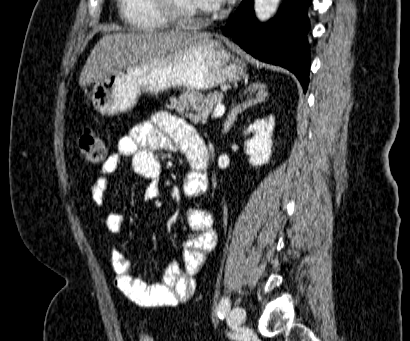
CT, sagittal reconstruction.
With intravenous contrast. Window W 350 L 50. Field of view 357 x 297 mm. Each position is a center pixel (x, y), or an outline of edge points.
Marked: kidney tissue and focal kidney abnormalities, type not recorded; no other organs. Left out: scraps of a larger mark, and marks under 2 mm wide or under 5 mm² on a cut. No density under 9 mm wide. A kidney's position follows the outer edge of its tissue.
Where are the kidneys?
Left kidney tissue: outline (272, 115) (274, 117) (274, 129) (271, 158) (268, 162) (263, 165) (251, 165) (248, 156) (244, 151) (244, 145) (246, 141) (254, 135) (254, 132) (252, 131) (247, 134) (246, 131) (250, 124) (253, 122) (259, 121).
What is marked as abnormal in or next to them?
No focal lesion is recorded in the left kidney on this cut.